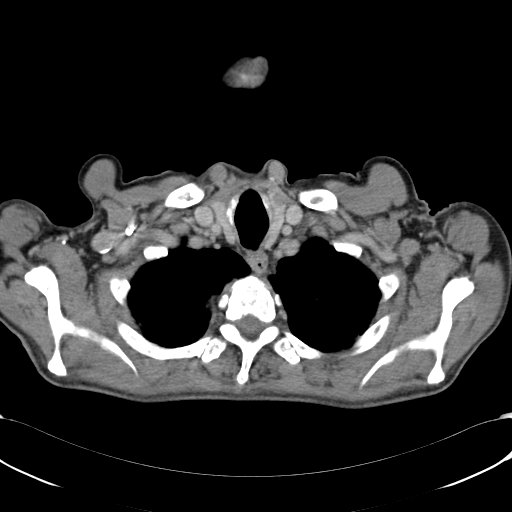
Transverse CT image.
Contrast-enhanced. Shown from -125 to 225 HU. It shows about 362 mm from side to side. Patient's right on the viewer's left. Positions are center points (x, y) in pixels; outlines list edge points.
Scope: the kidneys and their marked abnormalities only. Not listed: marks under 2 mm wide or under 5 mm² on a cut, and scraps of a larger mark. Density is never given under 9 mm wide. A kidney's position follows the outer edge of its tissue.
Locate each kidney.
No kidney is on this slice, which lies about 27 cm above the level of the kidneys.
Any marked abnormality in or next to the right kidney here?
No.
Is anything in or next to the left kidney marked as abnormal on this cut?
No.